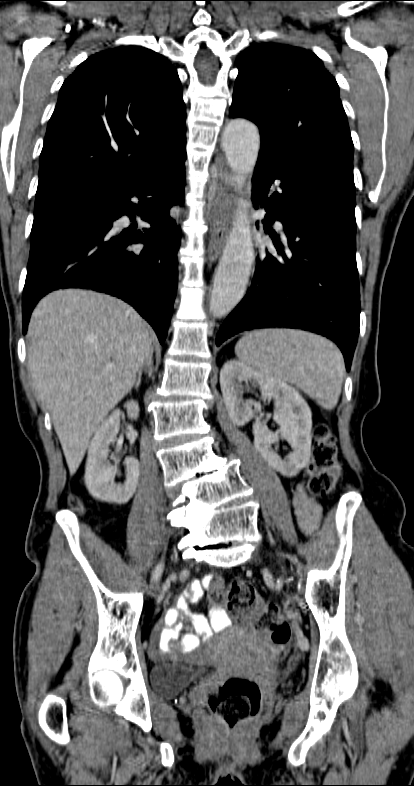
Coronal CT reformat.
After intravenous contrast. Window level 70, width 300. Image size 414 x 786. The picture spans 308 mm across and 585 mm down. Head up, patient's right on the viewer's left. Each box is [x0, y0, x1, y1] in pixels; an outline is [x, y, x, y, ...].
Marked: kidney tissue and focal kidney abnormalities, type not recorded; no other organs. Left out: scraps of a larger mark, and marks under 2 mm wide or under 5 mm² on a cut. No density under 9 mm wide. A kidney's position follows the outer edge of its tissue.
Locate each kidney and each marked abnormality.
Right kidney tissue: in two parts, outline [113, 411, 120, 411, 120, 427, 117, 435, 108, 447, 109, 451, 107, 456, 114, 468, 112, 476, 117, 482, 122, 482, 124, 480, 124, 474, 126, 469, 126, 456, 134, 456, 140, 462, 139, 480, 136, 492, 132, 498, 123, 504, 116, 504, 114, 502, 103, 502, 91, 496, 87, 491, 85, 483, 83, 481, 85, 466, 88, 458, 89, 446, 95, 436, 96, 429, 106, 420] and [124, 399, 141, 421]. Left kidney tissue: [218, 357, 314, 480].
No focal abnormality is recorded in the left kidney on this cut.